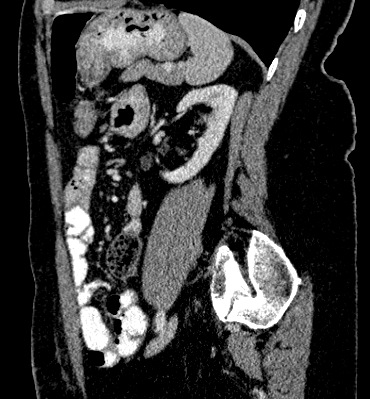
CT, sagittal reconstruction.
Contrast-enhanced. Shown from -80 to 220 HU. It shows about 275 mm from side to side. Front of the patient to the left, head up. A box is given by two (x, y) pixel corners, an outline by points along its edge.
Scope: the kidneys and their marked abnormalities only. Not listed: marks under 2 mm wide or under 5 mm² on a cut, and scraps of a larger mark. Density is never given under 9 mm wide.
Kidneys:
Left kidney tissue: outline (219, 84) (228, 85) (234, 88) (236, 91) (236, 101) (232, 109) (232, 113) (229, 118) (228, 124) (225, 128) (224, 135) (219, 145) (204, 166) (193, 176) (180, 180) (166, 179) (166, 175) (172, 174) (178, 169) (182, 168) (193, 156) (197, 148) (197, 139) (204, 132) (205, 129) (203, 115) (207, 114) (211, 110) (211, 109) (206, 104) (199, 104) (189, 110) (178, 113) (178, 104) (185, 95) (194, 89) (205, 88) (207, 86).
No focal abnormality is marked in the left kidney on this image.